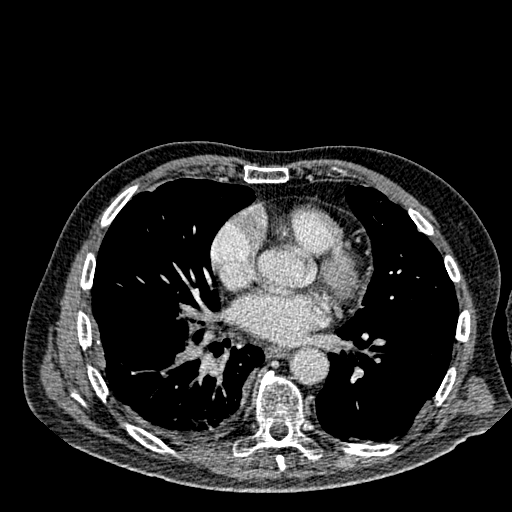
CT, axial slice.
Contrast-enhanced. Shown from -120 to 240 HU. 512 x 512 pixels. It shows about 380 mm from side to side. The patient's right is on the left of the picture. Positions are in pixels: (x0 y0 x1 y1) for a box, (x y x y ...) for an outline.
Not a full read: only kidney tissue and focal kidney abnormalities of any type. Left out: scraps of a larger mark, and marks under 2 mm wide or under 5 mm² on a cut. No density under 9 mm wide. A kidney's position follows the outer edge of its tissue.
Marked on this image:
This slice is about 12 cm above the level of the kidney and shows no kidney.